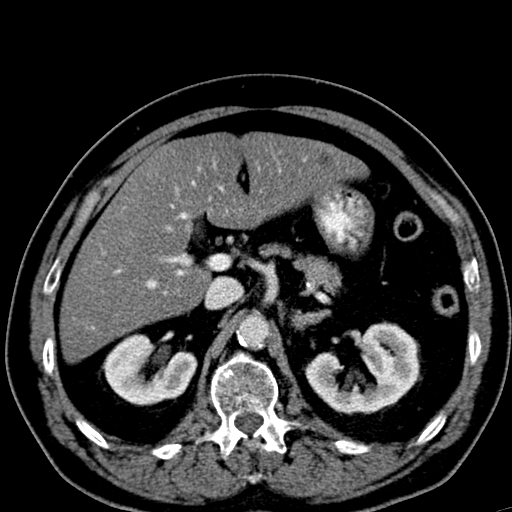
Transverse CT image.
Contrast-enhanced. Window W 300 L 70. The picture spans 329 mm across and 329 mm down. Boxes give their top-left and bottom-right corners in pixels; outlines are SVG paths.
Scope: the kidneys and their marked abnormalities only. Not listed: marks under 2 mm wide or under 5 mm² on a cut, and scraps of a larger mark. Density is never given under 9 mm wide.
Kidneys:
The right renal parenchyma is at x1=102 y1=335 x2=199 y2=407, at the level of its interpolar region. Left kidney tissue: x1=303 y1=323 x2=420 y2=414.
No focal abnormality is recorded in either kidney on this cut.